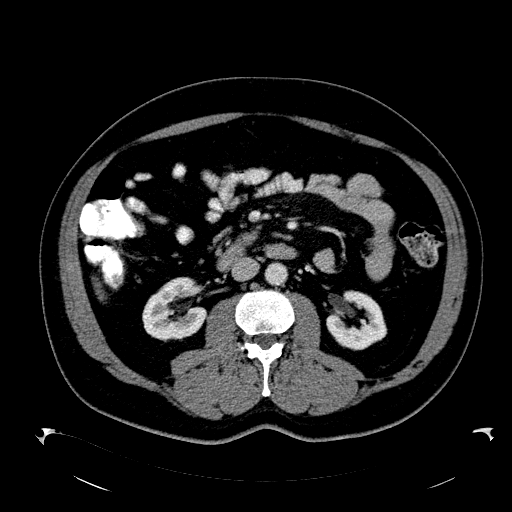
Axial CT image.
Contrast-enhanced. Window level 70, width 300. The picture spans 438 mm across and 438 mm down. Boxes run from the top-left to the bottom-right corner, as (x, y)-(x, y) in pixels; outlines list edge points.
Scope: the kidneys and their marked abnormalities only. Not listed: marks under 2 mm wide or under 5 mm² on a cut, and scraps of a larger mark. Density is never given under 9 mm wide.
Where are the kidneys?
Right kidney (140, 275)-(207, 341), at the level of its middle third. Left kidney tissue: (324, 289)-(388, 351).
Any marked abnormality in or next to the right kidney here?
Yes. Lesion of the right kidney, at (163, 291)-(170, 297); only its edge is cut here.
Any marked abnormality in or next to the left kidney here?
No. The left kidney shows no marked lesion here.